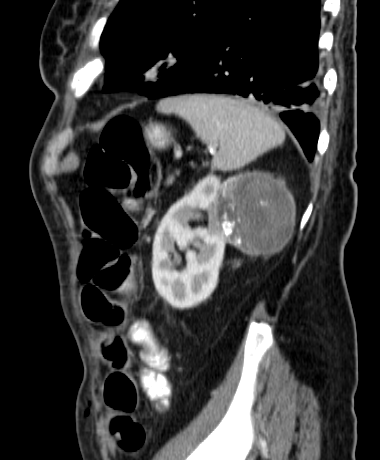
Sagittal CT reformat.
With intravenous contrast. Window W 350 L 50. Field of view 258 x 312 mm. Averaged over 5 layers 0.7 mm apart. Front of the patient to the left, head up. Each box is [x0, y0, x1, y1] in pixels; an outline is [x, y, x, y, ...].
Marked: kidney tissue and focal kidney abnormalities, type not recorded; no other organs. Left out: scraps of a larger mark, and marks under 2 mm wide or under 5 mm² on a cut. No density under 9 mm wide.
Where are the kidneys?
Left kidney tissue: outline [210, 175, 223, 182, 223, 190, 220, 192, 221, 195, 213, 203, 213, 207, 216, 210, 214, 218, 217, 221, 217, 226, 220, 228, 220, 232, 223, 238, 226, 240, 226, 249, 223, 258, 223, 263, 219, 273, 218, 282, 212, 294, 203, 303, 192, 308, 183, 310, 172, 308, 158, 294, 153, 281, 153, 243, 159, 226, 172, 206, 198, 183].
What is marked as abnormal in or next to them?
- The left kidney has an abnormality of 6.0 x 5.4 cm, posterior part, outline [254, 171, 268, 173, 281, 182, 281, 184, 291, 194, 295, 202, 295, 226, 292, 233, 292, 237, 289, 240, 289, 242, 279, 252, 257, 257, 245, 254, 232, 244, 227, 243, 222, 238, 220, 229, 217, 227, 217, 222, 214, 219, 216, 211, 213, 208, 213, 202, 221, 194, 220, 191, 223, 189, 224, 182, 231, 177, 235, 177, 240, 173, 251, 173]; mean about 45 HU, hypodense to the adjacent parenchyma (120 HU), with spots above 300 HU.